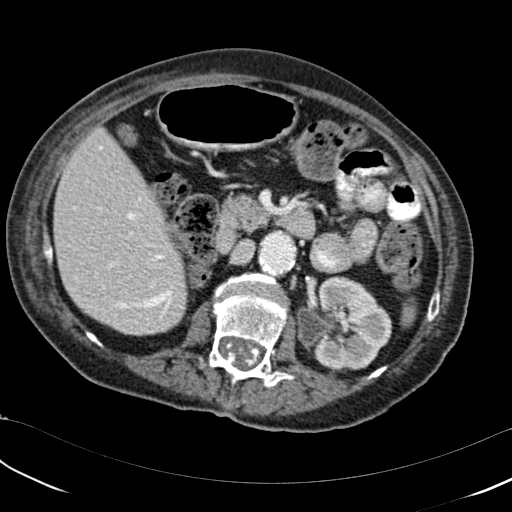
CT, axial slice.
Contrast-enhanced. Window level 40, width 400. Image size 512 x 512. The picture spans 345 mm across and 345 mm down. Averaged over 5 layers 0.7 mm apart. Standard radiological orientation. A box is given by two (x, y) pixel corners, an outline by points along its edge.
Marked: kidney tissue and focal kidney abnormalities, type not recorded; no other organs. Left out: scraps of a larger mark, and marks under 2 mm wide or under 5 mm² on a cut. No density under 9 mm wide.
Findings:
There is no right kidney. Left kidney tissue: (314, 275)-(394, 372), cut through its middle third.
No focal abnormality is marked in the left kidney on this image.